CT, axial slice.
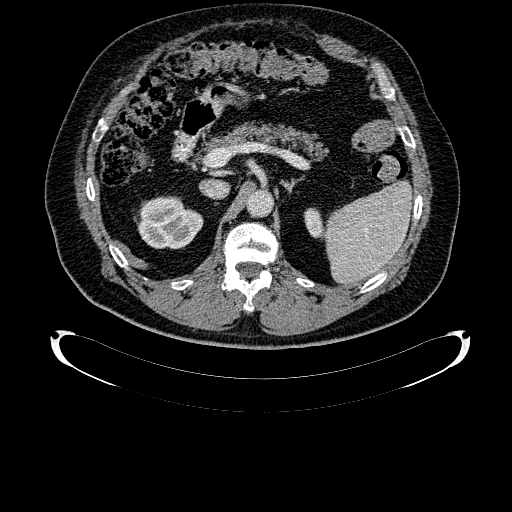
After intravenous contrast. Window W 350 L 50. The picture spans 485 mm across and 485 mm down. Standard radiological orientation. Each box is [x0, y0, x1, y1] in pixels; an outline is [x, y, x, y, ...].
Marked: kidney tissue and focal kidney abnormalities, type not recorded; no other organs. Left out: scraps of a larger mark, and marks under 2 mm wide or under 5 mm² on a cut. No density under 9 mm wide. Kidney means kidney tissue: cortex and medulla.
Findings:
Right kidney [137, 195, 205, 251]; the slice crosses its upper third. Left kidney tissue: [302, 206, 324, 240]; the slice crosses its upper third.
No focal abnormality is recorded in the left kidney on this cut.